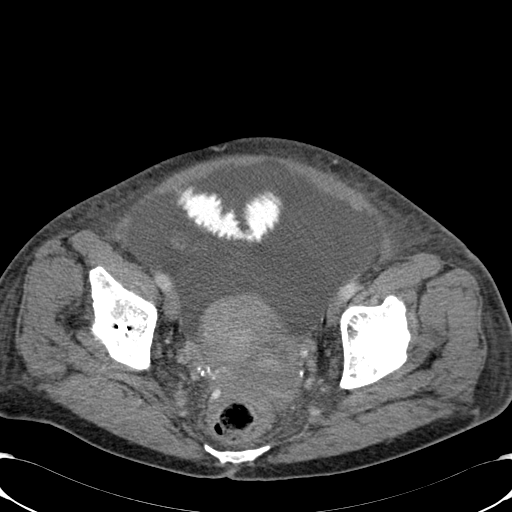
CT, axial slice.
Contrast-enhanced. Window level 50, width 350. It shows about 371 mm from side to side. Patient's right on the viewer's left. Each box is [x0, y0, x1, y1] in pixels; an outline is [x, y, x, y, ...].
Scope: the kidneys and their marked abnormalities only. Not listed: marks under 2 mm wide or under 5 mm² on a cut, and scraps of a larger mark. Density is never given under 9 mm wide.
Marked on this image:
No kidney is on this slice, which lies roughly 12 cm below the level of the kidneys.